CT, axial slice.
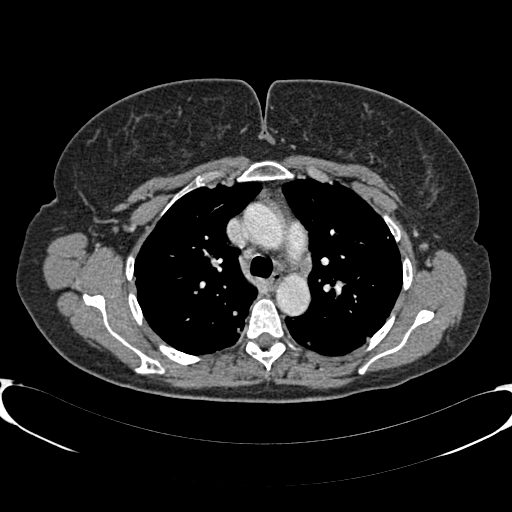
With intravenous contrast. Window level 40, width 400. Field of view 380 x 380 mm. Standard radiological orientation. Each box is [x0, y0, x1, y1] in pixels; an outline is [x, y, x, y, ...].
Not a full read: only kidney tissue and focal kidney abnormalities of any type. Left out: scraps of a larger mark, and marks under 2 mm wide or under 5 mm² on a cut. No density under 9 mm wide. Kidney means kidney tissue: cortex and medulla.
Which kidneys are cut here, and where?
The slice lies above the level of the kidneys, by about 14 cm; no kidney tissue is cut.
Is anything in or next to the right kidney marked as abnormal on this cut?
No.
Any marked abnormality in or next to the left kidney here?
No.